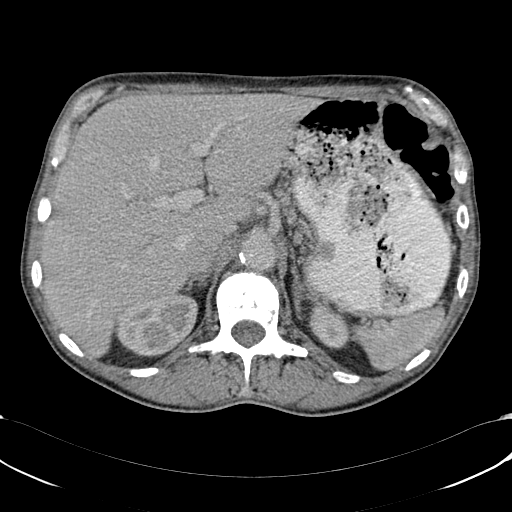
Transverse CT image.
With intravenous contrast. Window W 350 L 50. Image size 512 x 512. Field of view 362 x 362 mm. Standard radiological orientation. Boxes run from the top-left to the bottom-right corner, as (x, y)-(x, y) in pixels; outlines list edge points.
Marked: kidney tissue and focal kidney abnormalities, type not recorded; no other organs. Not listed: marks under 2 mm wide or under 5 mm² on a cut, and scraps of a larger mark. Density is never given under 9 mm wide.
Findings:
The right renal parenchyma is at (115, 293)-(200, 358), cut through its upper pole. Left kidney tissue: (309, 305)-(351, 350), cut through its upper pole.
No focal abnormality is marked in either kidney on this image.